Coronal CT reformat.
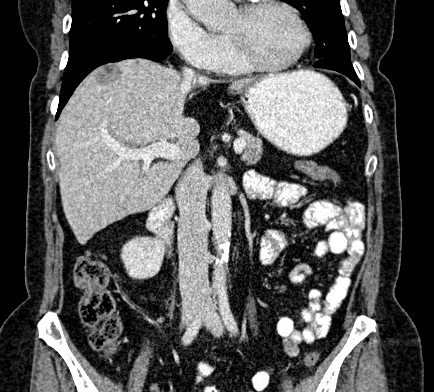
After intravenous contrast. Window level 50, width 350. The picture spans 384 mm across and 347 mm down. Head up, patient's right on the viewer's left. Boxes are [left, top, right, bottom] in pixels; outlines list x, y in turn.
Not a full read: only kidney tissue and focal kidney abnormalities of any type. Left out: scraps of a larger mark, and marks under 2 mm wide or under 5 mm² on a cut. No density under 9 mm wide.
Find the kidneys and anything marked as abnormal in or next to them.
Right kidney [120, 235, 167, 281]. The left kidney is not seen on this cut.
No focal abnormality is recorded in the right kidney on this cut.